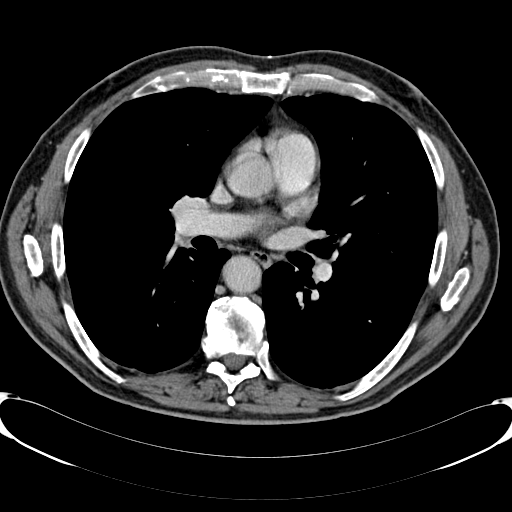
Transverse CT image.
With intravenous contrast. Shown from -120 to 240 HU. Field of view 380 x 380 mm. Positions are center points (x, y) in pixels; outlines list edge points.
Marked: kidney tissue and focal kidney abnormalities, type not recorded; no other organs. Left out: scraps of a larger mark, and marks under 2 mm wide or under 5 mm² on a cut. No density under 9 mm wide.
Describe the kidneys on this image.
The slice lies above the level of the kidneys, by about 14 cm; no kidney tissue is cut.